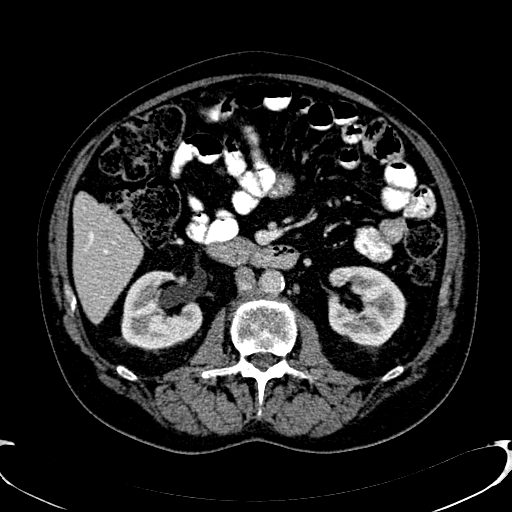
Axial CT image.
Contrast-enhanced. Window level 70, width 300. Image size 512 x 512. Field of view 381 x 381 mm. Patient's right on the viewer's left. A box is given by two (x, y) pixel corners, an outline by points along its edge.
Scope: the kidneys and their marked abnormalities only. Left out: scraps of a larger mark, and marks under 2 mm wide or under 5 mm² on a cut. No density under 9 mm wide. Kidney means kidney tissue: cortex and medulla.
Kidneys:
Right kidney tissue: outline (152, 271) (167, 271) (168, 273) (172, 273) (175, 275) (176, 277) (175, 281) (165, 282) (156, 290) (156, 312) (158, 314) (161, 314) (165, 317) (175, 316) (188, 302) (195, 302) (199, 306) (200, 311) (202, 312) (202, 323) (200, 324) (200, 327) (195, 335) (193, 335) (187, 340) (181, 341) (180, 343) (173, 345) (172, 347) (162, 348) (159, 351) (148, 351) (147, 349) (140, 347) (139, 345) (133, 345) (128, 343) (122, 336) (121, 332) (122, 318) (124, 317) (125, 300) (130, 288) (138, 278) (140, 278) (142, 275) (151, 273), cut through its interpolar region. Left kidney tissue: outline (351, 266) (371, 267) (372, 269) (378, 270) (381, 273) (387, 275) (398, 286) (398, 288) (403, 294) (404, 300) (406, 301) (406, 309) (404, 310) (402, 324) (392, 334) (390, 339) (386, 343) (380, 345) (379, 347) (370, 347) (369, 345) (357, 344) (348, 337) (340, 335) (329, 324) (328, 298) (329, 294) (331, 293) (335, 293) (339, 297) (340, 303) (349, 310) (351, 310) (353, 313) (359, 313) (363, 309) (363, 299) (358, 294) (353, 292) (352, 285) (350, 282) (348, 282) (343, 286) (333, 286) (329, 282) (329, 274) (333, 270) (338, 269) (339, 267); the slice crosses its interpolar region.
No abnormality is recorded in either kidney on this cut.